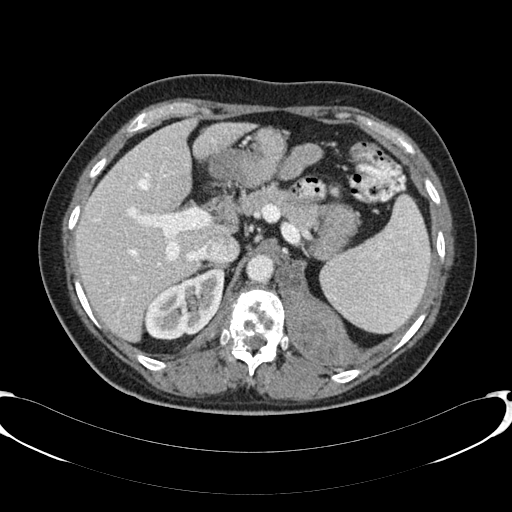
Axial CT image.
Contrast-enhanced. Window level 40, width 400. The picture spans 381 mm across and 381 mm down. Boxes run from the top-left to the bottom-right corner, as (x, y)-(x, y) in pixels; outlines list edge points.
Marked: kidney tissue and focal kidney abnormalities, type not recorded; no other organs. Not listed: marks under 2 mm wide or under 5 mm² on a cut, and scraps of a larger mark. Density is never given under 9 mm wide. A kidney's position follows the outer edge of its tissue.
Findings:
The right renal parenchyma is at (144, 268)-(226, 341); the slice crosses its upper third. The left kidney is not seen on this cut.
The right kidney shows no marked focal lesion here.